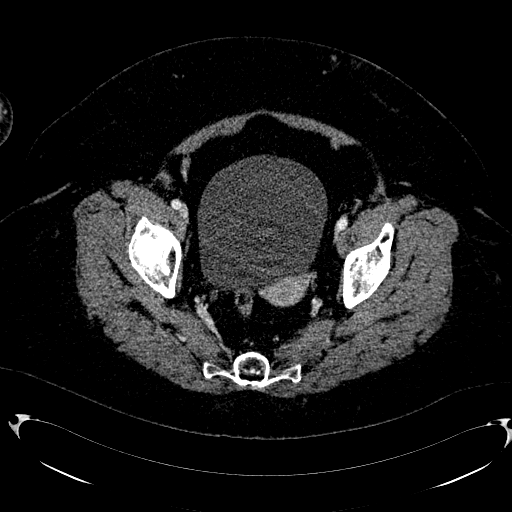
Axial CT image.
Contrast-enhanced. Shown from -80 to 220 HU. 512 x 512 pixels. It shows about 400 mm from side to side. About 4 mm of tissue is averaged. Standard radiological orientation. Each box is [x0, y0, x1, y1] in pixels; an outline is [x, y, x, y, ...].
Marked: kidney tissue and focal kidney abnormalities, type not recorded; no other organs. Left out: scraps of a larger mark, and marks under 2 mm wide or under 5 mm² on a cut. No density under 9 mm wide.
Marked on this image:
This slice is roughly 10 cm below the level of the kidneys and shows no kidney.